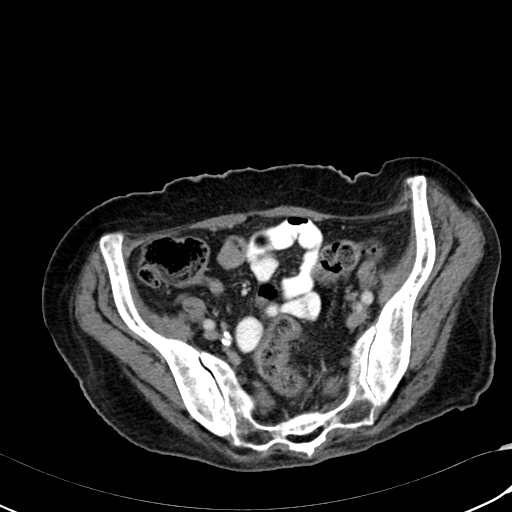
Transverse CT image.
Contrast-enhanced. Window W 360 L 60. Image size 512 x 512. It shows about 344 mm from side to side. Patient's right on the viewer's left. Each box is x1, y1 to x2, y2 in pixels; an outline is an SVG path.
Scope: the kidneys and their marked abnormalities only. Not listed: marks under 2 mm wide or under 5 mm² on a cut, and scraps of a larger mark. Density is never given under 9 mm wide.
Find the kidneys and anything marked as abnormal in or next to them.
No kidney is on this slice, which lies roughly 9 cm below the level of the kidneys.